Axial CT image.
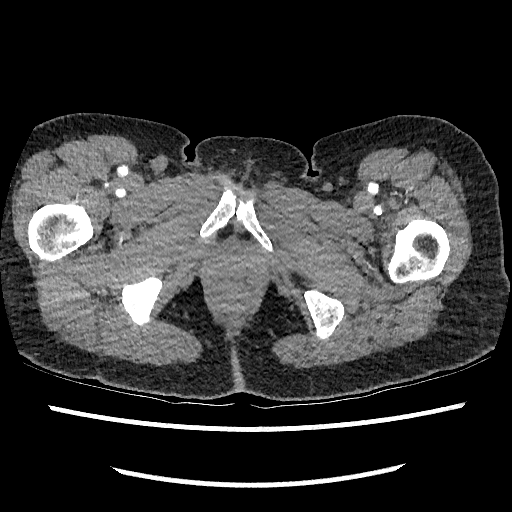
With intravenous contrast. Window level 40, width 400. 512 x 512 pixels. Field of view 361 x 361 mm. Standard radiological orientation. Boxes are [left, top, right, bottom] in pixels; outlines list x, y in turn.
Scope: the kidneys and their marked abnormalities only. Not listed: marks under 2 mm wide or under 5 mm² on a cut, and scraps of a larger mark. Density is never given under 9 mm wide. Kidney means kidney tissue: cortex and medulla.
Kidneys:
This slice is roughly 18 cm below the level of the kidneys and shows no kidney.